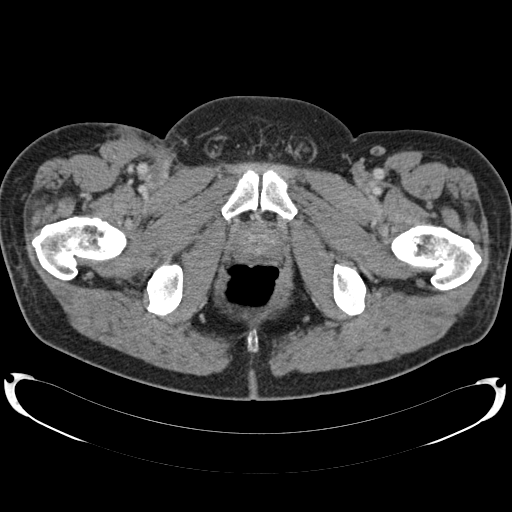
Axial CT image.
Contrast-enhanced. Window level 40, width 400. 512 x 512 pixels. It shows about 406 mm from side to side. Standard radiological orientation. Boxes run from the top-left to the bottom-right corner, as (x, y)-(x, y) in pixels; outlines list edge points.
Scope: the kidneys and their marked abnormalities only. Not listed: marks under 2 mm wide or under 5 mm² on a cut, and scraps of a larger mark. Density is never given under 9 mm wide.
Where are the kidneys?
No kidney is on this slice, which lies about 21 cm below the level of the kidneys.
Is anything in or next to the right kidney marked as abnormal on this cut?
No.
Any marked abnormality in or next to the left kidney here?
No.